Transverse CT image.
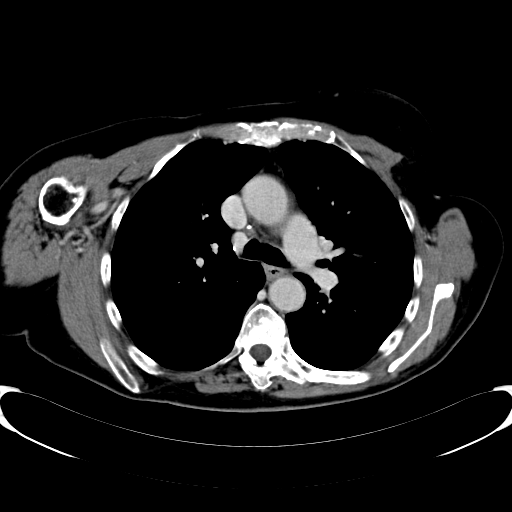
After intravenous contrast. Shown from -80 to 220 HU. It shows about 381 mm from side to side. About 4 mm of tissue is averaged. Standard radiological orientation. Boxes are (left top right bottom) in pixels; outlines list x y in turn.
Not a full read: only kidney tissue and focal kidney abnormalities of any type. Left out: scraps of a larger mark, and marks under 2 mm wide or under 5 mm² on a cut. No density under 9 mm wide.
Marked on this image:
The slice lies above the level of the kidneys, by roughly 12 cm; no kidney tissue is cut.